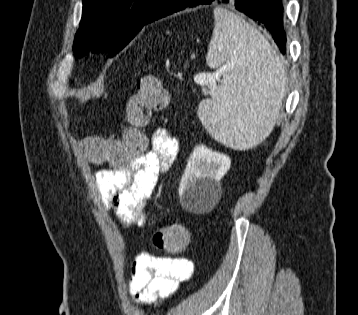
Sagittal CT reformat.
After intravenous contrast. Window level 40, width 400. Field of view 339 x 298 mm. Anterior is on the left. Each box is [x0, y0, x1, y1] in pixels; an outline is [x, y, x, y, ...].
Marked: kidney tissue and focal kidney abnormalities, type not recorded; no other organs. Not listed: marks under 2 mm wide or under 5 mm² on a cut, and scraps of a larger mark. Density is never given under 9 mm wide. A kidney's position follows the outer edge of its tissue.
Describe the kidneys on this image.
Left kidney tissue: outline [197, 146, 205, 146, 211, 150, 227, 155, 230, 160, 230, 168, 228, 169, 222, 182, 216, 182, 211, 176, 192, 179, 188, 182, 184, 194, 180, 196, 178, 193, 180, 182, 187, 167, 189, 157].
Abnormality of the left kidney, lower pole, 44 x 35 mm, outline [206, 176, 212, 176, 217, 182, 221, 183, 221, 198, 215, 208, 205, 214, 197, 214, 195, 212, 190, 212, 182, 209, 180, 198, 187, 186, 187, 182, 192, 178, 195, 179, 197, 177]; about 5 HU inside, darker than the nearby kidney tissue (about 115 HU).